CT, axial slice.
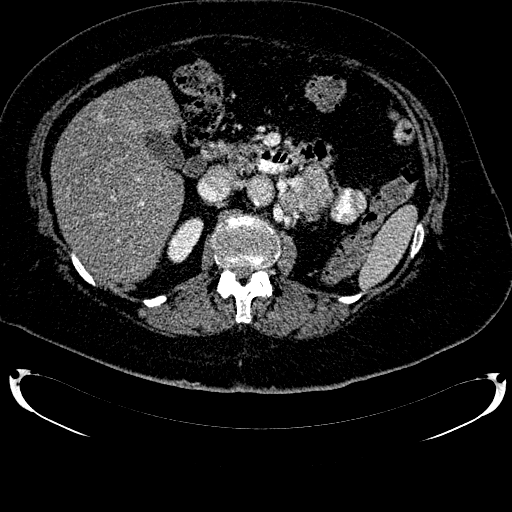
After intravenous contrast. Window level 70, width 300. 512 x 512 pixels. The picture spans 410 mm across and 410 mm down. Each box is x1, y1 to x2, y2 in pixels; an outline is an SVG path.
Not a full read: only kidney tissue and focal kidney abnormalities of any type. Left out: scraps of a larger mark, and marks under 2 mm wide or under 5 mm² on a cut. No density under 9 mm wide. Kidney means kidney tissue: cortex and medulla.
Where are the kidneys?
The right renal parenchyma is at x1=167 y1=217 x2=204 y2=264. No left kidney on this image.
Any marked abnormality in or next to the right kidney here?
No. No focal abnormality is marked in the right kidney on this image.
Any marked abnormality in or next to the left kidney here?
No.